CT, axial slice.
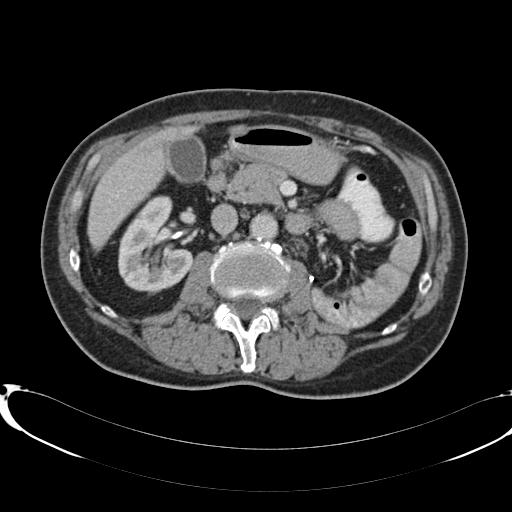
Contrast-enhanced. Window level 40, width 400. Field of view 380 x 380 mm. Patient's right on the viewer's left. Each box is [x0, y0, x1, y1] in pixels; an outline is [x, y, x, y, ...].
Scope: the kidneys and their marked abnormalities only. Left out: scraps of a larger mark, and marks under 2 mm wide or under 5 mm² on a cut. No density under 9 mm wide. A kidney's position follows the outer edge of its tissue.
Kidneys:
The right renal parenchyma is at [117, 195, 195, 294]. The left kidney is absent.
The right kidney shows no marked lesion here.